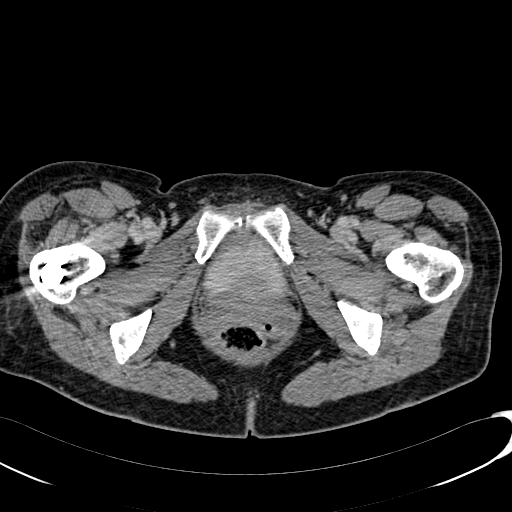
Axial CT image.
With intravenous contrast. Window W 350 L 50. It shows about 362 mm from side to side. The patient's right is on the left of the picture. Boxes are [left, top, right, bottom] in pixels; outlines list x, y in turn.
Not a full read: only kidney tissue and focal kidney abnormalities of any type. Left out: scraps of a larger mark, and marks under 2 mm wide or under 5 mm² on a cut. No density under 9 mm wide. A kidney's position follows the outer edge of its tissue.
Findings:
This slice is about 22 cm below the level of the kidneys and shows no kidney.